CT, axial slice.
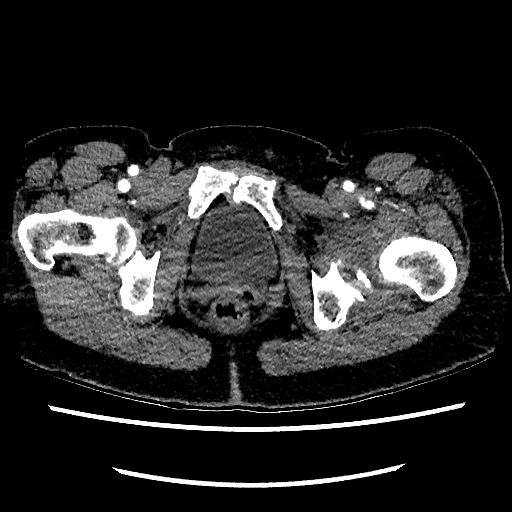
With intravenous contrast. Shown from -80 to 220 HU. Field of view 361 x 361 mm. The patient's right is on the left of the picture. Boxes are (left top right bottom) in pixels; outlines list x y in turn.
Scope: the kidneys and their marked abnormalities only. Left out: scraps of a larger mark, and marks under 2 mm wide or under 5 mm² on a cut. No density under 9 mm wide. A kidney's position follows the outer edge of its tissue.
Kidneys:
This slice is roughly 16 cm below the level of the kidneys and shows no kidney.